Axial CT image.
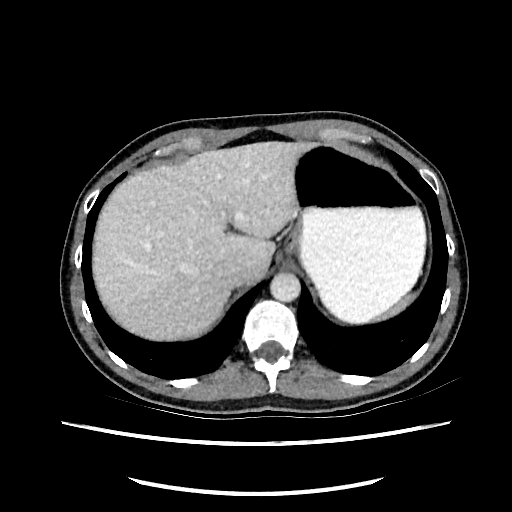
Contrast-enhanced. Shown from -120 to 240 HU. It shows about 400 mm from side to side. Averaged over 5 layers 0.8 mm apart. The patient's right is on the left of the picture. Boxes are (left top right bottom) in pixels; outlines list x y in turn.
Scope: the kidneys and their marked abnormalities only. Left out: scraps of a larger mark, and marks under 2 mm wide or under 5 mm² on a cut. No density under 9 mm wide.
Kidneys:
No kidney is on this slice, which lies about 3 cm above the level of the kidneys.